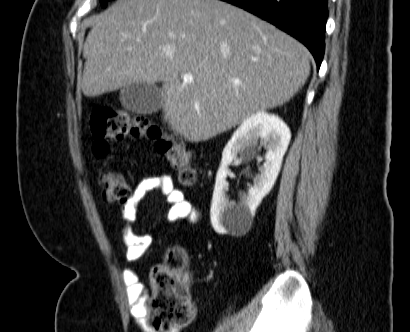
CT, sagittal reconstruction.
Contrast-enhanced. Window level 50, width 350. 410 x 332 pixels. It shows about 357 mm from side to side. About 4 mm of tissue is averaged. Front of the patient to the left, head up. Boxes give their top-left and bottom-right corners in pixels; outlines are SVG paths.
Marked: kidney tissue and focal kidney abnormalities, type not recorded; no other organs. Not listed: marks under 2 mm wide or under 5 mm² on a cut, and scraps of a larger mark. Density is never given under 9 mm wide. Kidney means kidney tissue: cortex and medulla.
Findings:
Right kidney tissue: outline M257 112L279 116L290 129L291 139L288 144V148L283 156L278 177L273 187L259 204L254 213L247 206L241 203V196L248 191L250 186L254 182V178L259 172V168L263 165L265 161L266 151L263 145L259 140L254 146L242 150L236 155L231 164L228 166L225 179L226 194L234 204L223 209L224 211L220 216V223L224 227L226 234H219L212 226L210 211L213 192L215 190L217 174L221 163L222 152L228 141L242 123L251 115Z.
31 x 29 mm focal lesion of the right kidney, lower pole, outline M234 203H243L245 205H247L252 211L253 216V224L251 229L241 238L227 234L220 224V214L224 210L223 207L232 205Z; average density 10 HU, darker than the nearby kidney tissue (about 145 HU).